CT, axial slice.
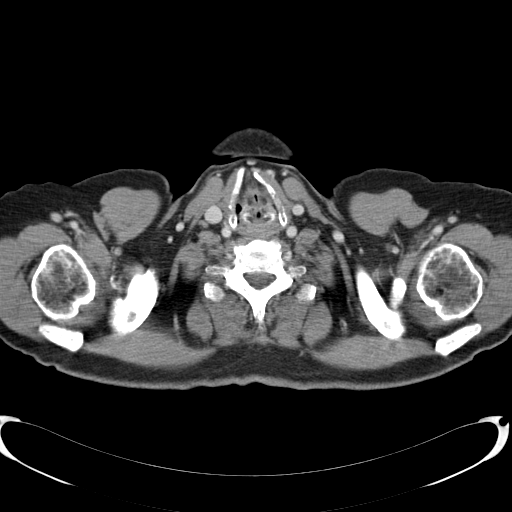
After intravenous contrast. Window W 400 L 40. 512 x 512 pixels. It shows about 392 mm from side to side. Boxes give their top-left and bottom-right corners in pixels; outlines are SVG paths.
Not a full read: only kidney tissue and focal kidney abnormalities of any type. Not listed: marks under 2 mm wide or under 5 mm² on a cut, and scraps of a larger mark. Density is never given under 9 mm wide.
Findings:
No kidney is on this slice, which lies roughly 29 cm above the level of the kidneys.